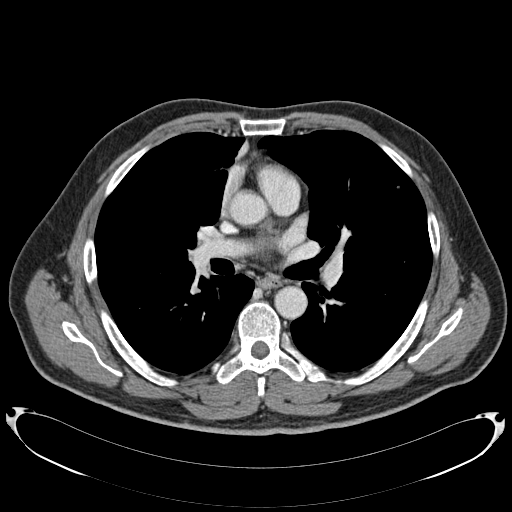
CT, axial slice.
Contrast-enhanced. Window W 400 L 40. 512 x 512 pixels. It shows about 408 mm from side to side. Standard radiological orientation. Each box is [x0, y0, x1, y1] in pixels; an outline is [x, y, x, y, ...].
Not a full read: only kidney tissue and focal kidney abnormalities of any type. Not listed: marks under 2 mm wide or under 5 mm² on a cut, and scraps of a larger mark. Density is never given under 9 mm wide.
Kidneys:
The slice lies above the level of the kidneys, by roughly 17 cm; no kidney tissue is cut.